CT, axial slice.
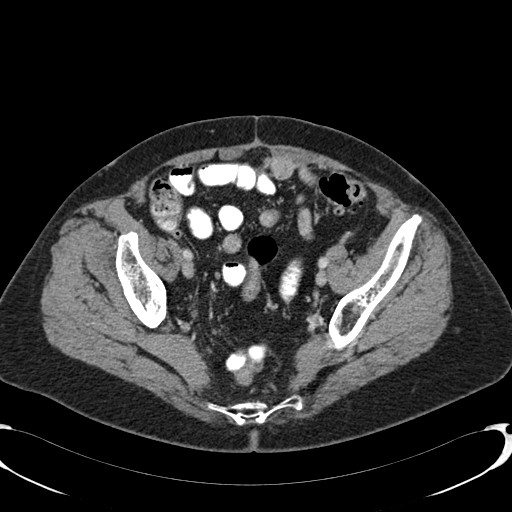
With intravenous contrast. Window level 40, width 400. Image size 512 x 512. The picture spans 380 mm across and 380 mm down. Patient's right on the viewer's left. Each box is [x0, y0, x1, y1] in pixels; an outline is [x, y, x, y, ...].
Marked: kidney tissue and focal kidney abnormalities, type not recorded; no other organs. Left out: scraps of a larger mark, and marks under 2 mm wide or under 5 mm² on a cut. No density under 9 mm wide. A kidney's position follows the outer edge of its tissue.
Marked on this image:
This slice is roughly 10 cm below the level of the kidneys and shows no kidney.